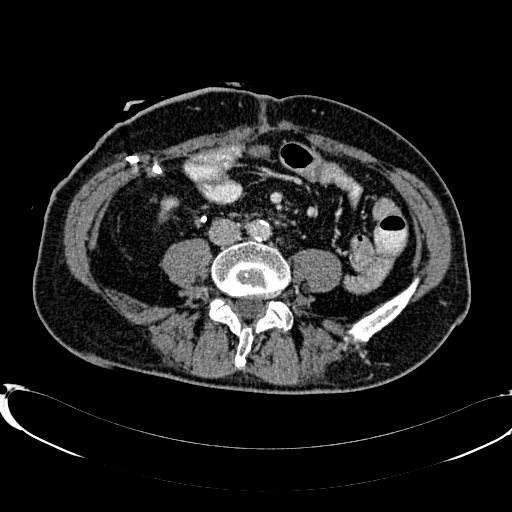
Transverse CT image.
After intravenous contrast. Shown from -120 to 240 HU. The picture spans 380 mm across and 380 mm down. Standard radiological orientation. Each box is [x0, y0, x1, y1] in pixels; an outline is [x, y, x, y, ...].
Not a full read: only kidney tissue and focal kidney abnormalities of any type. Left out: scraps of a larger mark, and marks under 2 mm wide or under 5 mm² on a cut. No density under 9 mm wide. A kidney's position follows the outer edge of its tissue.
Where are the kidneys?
Right kidney tissue: outline [167, 198, 177, 199, 178, 205, 171, 211, 166, 220, 162, 220, 163, 202], at the level of its lower pole. The left kidney is not seen on this cut.
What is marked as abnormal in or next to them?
Right renal focal abnormality, at [148, 192, 159, 205]; only its edge is cut here.